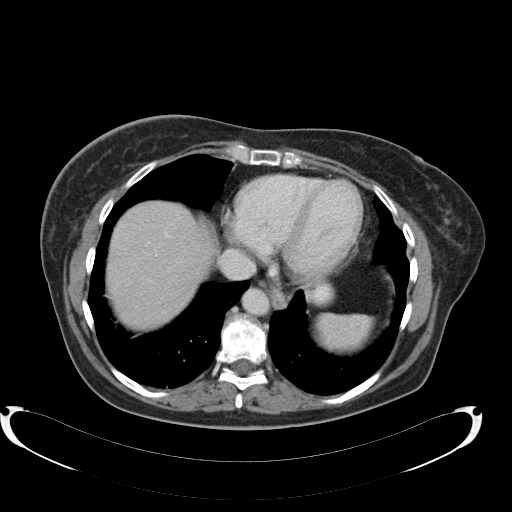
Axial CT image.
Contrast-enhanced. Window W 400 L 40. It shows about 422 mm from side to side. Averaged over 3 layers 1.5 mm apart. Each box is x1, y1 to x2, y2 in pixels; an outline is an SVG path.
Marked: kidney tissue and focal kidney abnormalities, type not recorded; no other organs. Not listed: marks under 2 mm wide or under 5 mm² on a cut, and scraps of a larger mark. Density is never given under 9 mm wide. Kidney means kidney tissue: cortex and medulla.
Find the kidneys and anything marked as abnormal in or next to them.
The slice lies above the level of the kidneys, by about 6 cm; no kidney tissue is cut.